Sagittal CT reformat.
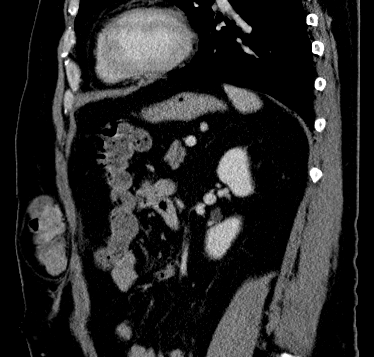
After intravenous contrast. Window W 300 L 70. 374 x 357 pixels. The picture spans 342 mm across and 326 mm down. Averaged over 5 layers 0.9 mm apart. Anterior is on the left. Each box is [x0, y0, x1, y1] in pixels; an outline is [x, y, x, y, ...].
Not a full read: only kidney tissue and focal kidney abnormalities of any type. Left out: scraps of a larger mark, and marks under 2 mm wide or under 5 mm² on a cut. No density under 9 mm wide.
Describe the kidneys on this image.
Left kidney tissue: in two parts, outline [230, 216, 237, 216, 241, 218, 241, 226, 236, 236, 236, 240, 233, 243, 231, 248, 221, 259, 213, 261, 210, 259, 208, 255, 208, 252, 204, 245, 204, 239, 209, 229, 215, 227, 220, 222] and outline [231, 149, 241, 149, 245, 151, 248, 155, 248, 169, 252, 180, 253, 190, 250, 194, 244, 197, 239, 197, 233, 194, 231, 190, 221, 182, 218, 176, 217, 167, 219, 162, 224, 153].
The left kidney shows no marked focal lesion here.